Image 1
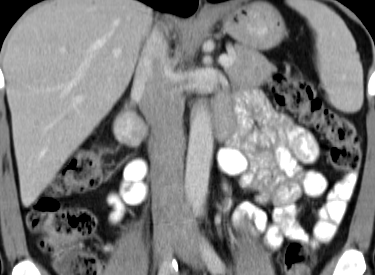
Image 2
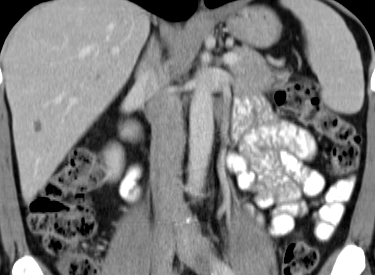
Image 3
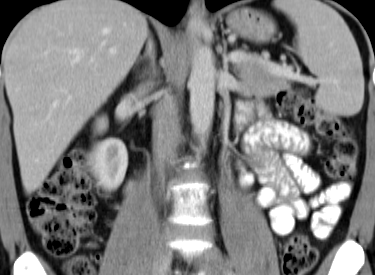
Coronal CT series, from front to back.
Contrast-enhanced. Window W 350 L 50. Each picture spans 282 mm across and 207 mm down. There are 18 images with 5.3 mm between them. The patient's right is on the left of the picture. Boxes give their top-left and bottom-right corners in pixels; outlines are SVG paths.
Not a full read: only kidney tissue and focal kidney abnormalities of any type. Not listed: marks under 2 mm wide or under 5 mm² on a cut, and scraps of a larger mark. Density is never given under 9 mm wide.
Right kidney: first seen on image 2. On image 2, right kidney x1=103 y1=142 x2=126 y2=182. No focal lesion is marked on images 1 to 3.
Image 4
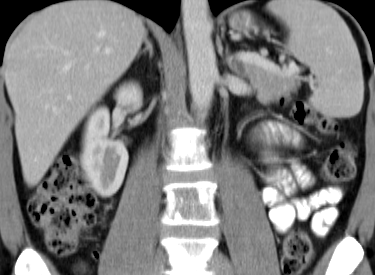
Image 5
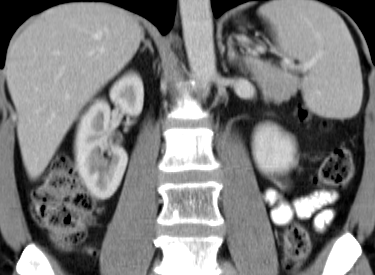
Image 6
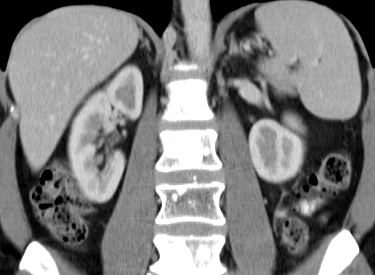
The left kidney comes into view on image 5. On image 6, right kidney x1=67 y1=63 x2=145 y2=205 and left kidney x1=247 y1=112 x2=306 y2=185. No focal lesion is marked on images 4 to 6.
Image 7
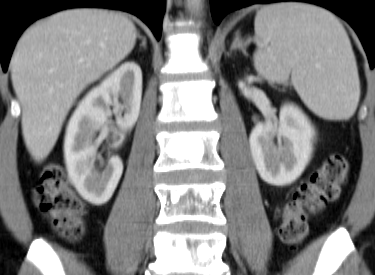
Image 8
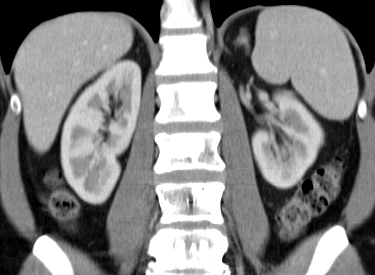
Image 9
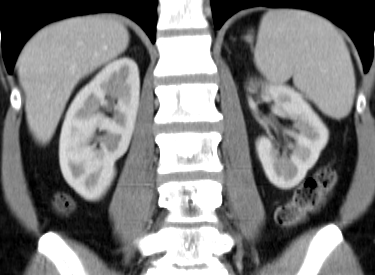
Image 7: right kidney x1=62 y1=60 x2=144 y2=207 and left kidney x1=247 y1=102 x2=318 y2=188. Images 7 to 9: no focal lesion recorded.
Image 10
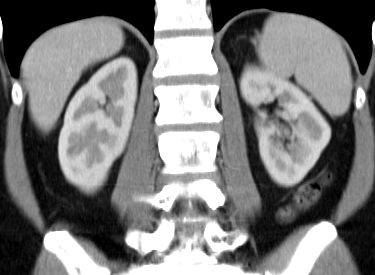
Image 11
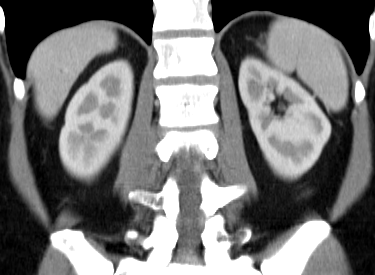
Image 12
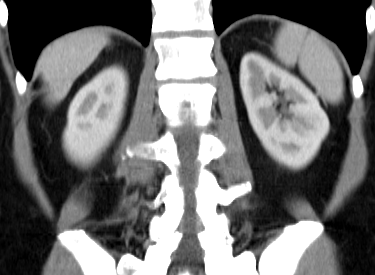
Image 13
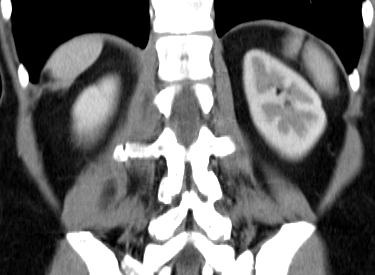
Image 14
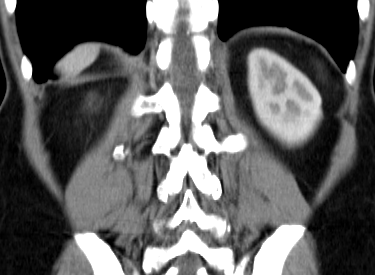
Image 11: right kidney x1=57 y1=58 x2=136 y2=180 and left kidney x1=236 y1=56 x2=333 y2=180. No focal lesion is marked on images 10 to 14. Right kidney: last seen on image 13.
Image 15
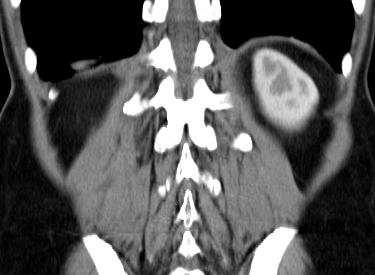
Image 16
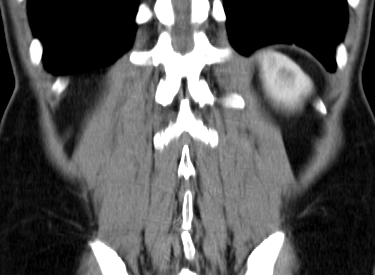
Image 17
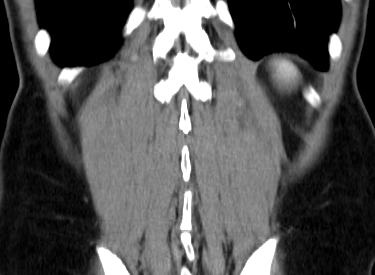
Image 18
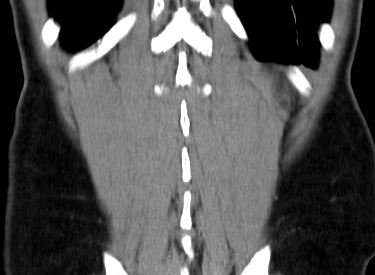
No focal lesion is marked on images 15 to 18. The left kidney ends on image 17.
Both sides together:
Right kidney: about 11.5 cm long, about 160 mL of kidney tissue, no marked focal lesions.
Left kidney: about 11.5 cm long, about 150 mL of kidney tissue, no marked focal lesions.